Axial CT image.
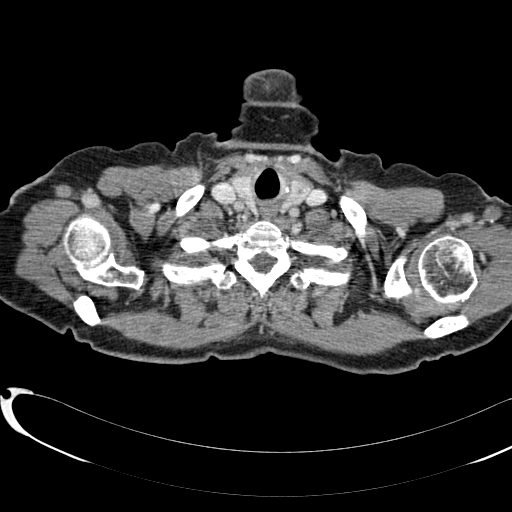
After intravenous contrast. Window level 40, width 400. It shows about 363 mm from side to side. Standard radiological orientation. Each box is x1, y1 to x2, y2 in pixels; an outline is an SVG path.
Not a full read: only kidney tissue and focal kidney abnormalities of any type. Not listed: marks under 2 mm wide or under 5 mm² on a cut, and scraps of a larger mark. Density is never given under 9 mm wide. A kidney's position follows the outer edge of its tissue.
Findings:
This slice is about 26 cm above the level of the kidneys and shows no kidney.